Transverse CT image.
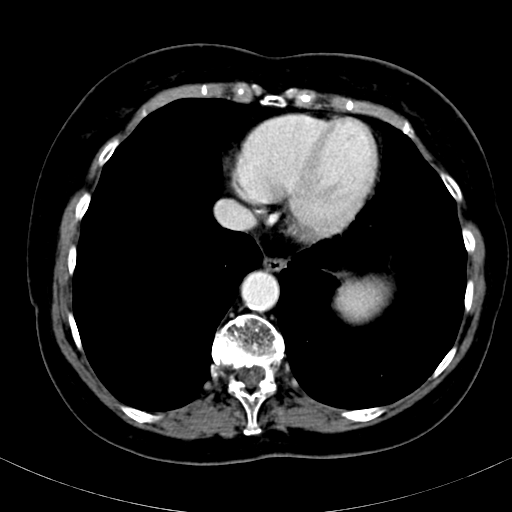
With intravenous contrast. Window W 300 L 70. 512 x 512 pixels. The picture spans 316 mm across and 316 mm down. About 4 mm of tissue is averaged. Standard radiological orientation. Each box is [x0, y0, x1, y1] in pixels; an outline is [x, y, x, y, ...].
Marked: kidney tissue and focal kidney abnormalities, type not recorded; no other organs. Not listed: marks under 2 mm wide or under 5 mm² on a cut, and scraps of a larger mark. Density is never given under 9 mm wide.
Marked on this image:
The slice lies above the level of the kidneys, by less than 3 cm; no kidney tissue is cut.